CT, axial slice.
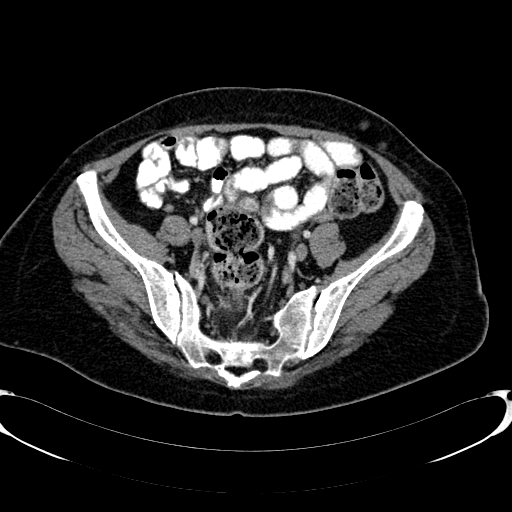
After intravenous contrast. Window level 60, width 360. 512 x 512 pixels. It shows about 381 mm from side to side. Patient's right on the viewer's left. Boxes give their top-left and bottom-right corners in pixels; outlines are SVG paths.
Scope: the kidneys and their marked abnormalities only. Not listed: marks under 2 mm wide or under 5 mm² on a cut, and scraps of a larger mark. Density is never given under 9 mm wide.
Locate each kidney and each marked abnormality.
The slice lies below the level of the kidneys, by roughly 8 cm; no kidney tissue is cut.